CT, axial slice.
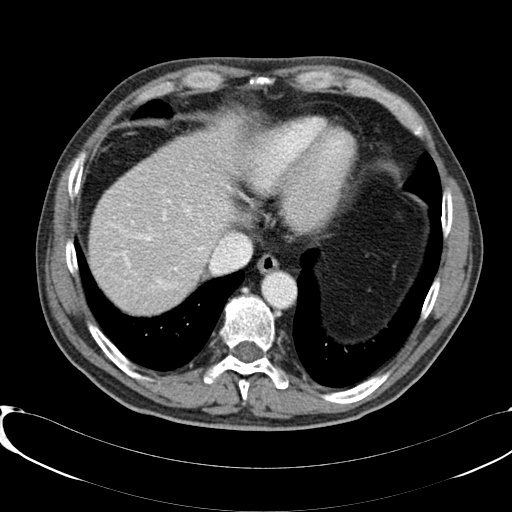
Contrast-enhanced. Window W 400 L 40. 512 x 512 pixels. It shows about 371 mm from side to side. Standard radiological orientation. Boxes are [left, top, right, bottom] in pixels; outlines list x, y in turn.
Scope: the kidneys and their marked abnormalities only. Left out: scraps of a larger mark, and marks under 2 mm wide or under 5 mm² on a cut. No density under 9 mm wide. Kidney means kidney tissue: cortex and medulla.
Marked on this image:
This slice is roughly 6 cm above the level of the kidneys and shows no kidney.